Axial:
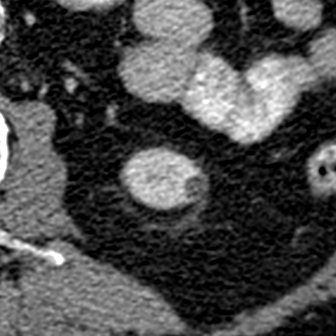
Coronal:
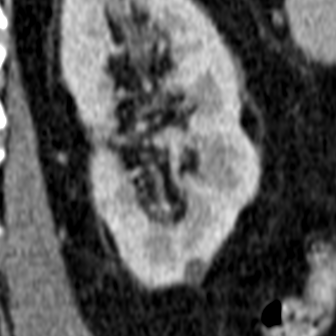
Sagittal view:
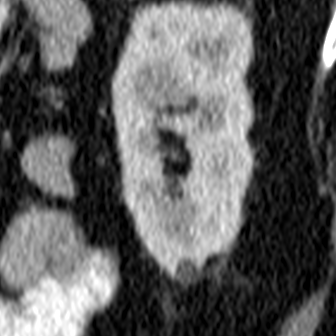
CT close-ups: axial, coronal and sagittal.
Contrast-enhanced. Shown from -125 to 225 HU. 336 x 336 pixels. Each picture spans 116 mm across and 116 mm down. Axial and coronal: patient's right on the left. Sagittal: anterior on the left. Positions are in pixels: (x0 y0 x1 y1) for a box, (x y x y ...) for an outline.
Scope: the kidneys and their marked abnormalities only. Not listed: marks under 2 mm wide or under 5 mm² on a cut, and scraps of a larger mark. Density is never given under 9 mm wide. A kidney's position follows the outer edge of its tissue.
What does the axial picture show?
Left kidney tissue: outline (161 145 166 148 175 148 179 150 182 155 194 160 195 165 201 167 204 173 199 176 194 174 183 183 183 191 186 197 191 201 175 210 155 210 150 207 145 207 143 203 131 195 126 186 126 179 123 174 128 158 131 155 136 155 141 148 155 148), at the level of its lower pole.
| Finding | Site and notes | Size | Density | Location |
|---|---|---|---|---|
| focal lesion, left kidney | lateral part | 1.0 x 0.8 cm | - | (181 172 211 200) |
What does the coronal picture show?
Left kidney tissue: outline (63 0 191 0 207 15 211 23 217 29 225 48 233 58 238 77 243 86 243 129 259 155 259 185 257 194 238 216 231 234 226 238 217 255 209 263 199 258 190 258 187 261 183 269 183 277 185 282 182 284 160 289 143 287 133 278 126 264 120 257 114 238 100 217 97 204 93 200 90 180 90 161 93 155 93 143 89 131 77 112 73 97 67 89 62 73 61 20) (cut off by the picture's edge).
| Finding | Site and notes | Size | Density | Location |
|---|---|---|---|---|
| focal lesion, left kidney | lateral lower pole | 1.0 x 0.9 cm | - | (181 256 209 286) |
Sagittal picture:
Left kidney tissue: outline (168 4 232 6 250 23 253 45 253 56 247 82 253 108 253 121 249 136 253 154 253 165 250 184 244 197 241 224 236 241 226 252 213 255 202 267 199 267 191 258 181 258 175 268 178 274 177 281 174 281 148 253 136 228 131 212 123 199 122 164 119 155 113 99 115 77 123 50 131 34 133 20 137 15 150 6).
| Finding | Site and notes | Size | Density | Location |
|---|---|---|---|---|
| focal lesion, left kidney | lower pole | 1.0 x 0.8 cm | - | (173 256 200 286) |
The focal lesion at (181 172 211 200) (axial), (181 256 209 286) (coronal) and (173 256 200 286) (sagittal) is one and the same: left kidney, lateral lower pole, 9 mm wide, 8 mm deep and 9 mm tall on these cuts.